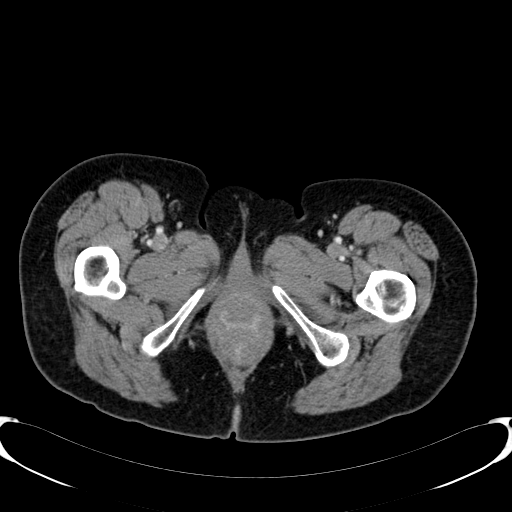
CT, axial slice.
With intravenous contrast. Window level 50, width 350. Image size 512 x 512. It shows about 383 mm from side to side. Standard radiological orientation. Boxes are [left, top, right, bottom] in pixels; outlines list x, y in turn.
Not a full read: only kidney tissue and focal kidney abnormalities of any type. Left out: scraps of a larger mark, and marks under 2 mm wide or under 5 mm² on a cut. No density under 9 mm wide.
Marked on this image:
This slice is about 21 cm below the level of the kidneys and shows no kidney.